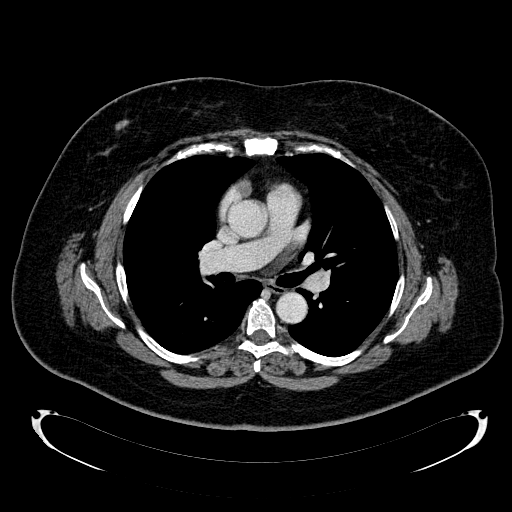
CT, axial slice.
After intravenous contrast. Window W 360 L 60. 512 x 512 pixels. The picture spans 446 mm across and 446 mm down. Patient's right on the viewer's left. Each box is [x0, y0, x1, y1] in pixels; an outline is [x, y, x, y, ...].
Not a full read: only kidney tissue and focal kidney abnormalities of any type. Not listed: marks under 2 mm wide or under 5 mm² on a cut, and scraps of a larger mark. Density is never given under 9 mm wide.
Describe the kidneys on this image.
No kidney is on this slice, which lies roughly 15 cm above the level of the kidneys.